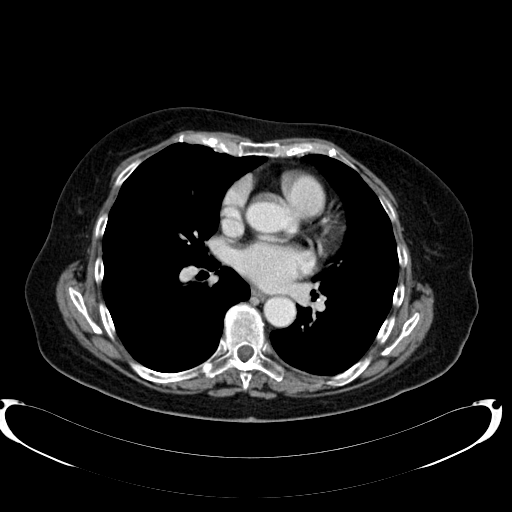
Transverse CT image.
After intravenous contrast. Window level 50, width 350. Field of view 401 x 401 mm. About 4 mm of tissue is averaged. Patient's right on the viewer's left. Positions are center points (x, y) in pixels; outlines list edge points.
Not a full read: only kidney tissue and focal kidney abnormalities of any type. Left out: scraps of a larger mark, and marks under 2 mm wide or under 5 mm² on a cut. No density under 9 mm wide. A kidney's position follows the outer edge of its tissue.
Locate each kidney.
No kidney is on this slice, which lies about 11 cm above the level of the kidneys.
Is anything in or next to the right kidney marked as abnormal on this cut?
No.
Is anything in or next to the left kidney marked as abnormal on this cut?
No.